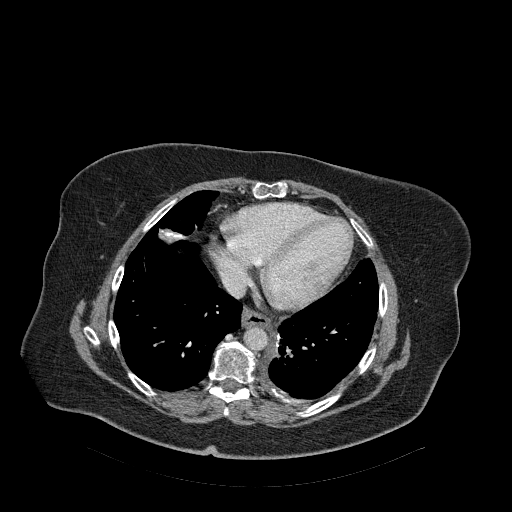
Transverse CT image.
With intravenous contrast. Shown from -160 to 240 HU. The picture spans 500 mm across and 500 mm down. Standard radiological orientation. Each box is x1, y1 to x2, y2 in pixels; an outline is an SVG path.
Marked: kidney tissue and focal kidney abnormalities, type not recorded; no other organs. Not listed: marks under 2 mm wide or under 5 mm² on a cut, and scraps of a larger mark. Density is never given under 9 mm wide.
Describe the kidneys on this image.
This slice is roughly 9 cm above the level of the kidneys and shows no kidney.